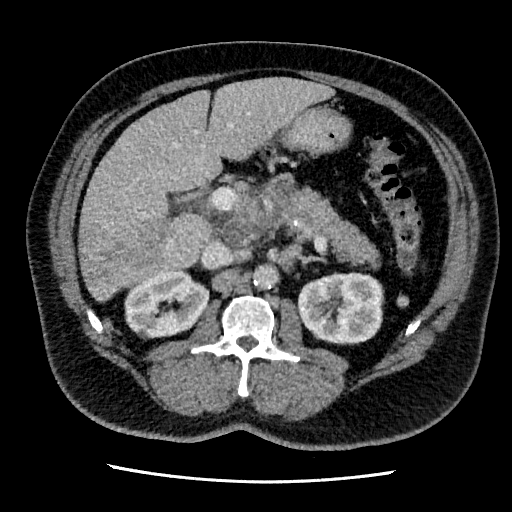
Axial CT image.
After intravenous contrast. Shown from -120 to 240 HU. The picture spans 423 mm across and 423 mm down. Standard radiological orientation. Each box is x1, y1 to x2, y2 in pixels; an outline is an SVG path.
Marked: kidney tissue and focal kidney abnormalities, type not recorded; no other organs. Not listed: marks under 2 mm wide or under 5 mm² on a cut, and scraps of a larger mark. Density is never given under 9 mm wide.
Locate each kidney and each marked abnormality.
Right kidney tissue: outline M174 270L187 273L194 283L201 285L207 289V307L199 319L189 330L181 331L176 335L149 338V335L146 333L144 329H142L136 332L127 322L126 299L128 294L133 288L148 278L159 273H165Z. Left kidney tissue: x1=296 y1=272 x2=386 y2=346.
| Finding | Site and notes | Size | Density | Location |
|---|---|---|---|---|
| abnormality, right kidney | posterolateral part | 10 mm | - | x1=137 y1=328 x2=150 y2=340 |
No abnormality is recorded in the left kidney on this cut.